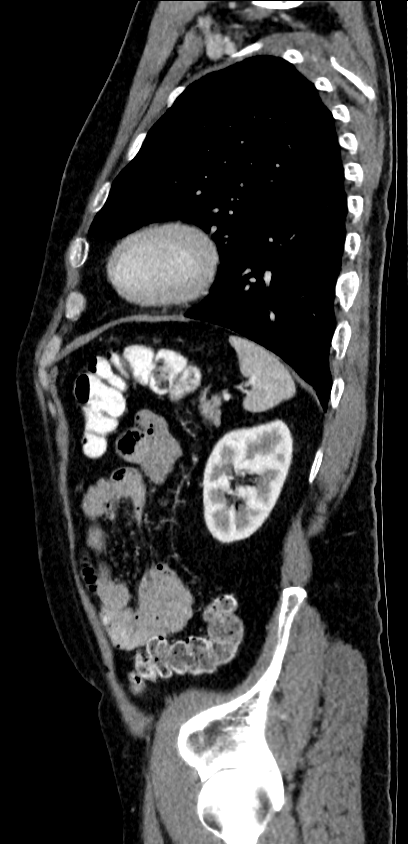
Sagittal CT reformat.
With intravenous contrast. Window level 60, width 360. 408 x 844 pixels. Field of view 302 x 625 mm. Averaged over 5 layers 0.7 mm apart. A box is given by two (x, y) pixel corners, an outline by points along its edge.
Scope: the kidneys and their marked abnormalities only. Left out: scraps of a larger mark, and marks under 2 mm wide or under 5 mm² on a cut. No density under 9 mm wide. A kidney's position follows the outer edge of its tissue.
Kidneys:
Left kidney tissue: (201, 419)-(294, 545).